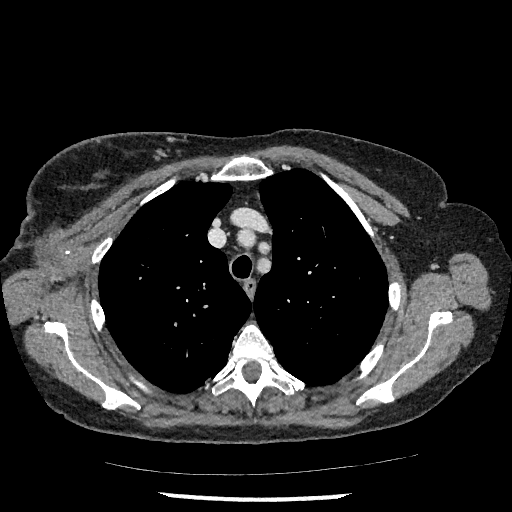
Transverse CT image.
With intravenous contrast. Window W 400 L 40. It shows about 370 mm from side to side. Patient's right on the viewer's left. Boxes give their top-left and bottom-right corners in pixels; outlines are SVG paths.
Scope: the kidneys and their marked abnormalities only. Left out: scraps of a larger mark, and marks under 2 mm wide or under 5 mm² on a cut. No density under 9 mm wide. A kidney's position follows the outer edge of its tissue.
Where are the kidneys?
This slice is about 22 cm above the level of the kidneys and shows no kidney.
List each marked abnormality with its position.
None.